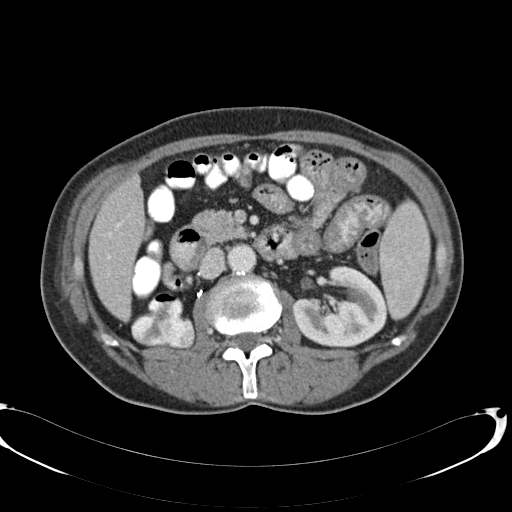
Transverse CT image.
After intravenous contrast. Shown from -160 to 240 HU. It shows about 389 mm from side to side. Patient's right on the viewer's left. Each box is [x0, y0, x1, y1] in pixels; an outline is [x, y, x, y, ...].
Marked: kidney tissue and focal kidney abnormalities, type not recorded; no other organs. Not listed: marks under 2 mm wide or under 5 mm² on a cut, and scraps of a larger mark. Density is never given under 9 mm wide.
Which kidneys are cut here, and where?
The right kidney is absent. Left kidney tissue: outline [336, 267, 350, 267, 351, 269, 357, 270, 367, 276, 378, 287, 380, 293, 384, 297, 384, 300, 386, 301, 387, 317, 383, 328, 369, 340, 354, 346, 328, 346, 319, 344, 318, 342, 311, 340, 301, 332, 299, 326, 297, 325, 294, 315, 296, 301, 303, 299, 317, 300, 319, 307, 319, 308, 321, 305, 322, 310, 326, 315, 329, 315, 330, 313, 336, 313, 338, 311, 338, 305, 342, 301, 354, 300, 353, 299, 351, 299, 349, 291, 345, 287, 334, 284, 330, 279, 330, 271, 335, 269], at the level of its interpolar region.
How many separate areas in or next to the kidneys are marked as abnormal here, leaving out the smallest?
None to list on this cut.